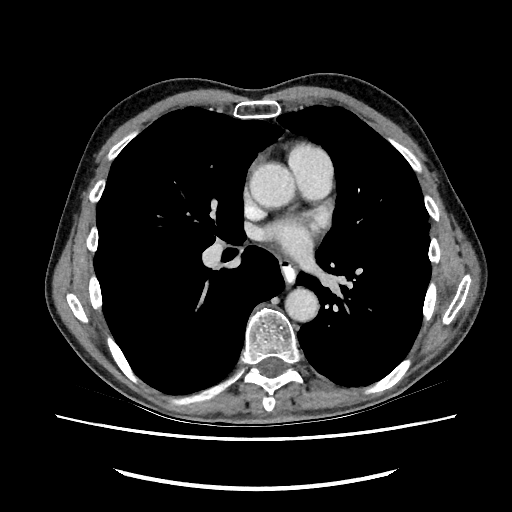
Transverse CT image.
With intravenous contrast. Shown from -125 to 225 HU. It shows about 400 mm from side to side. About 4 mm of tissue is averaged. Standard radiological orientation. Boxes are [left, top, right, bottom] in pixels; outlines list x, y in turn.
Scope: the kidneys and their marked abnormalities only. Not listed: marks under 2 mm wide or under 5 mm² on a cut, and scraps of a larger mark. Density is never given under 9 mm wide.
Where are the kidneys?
No kidney is on this slice, which lies roughly 12 cm above the level of the kidneys.
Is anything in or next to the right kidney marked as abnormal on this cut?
No.
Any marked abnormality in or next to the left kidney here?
No.